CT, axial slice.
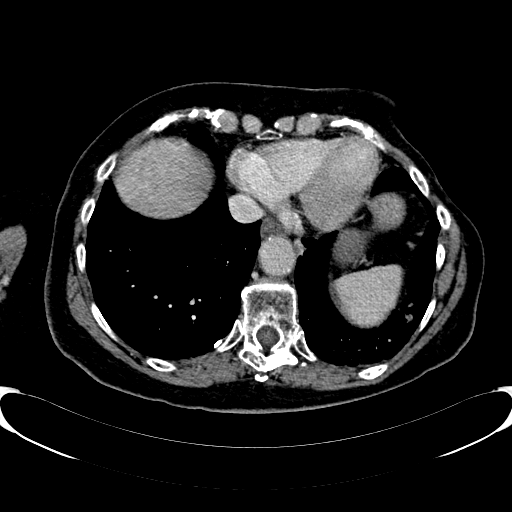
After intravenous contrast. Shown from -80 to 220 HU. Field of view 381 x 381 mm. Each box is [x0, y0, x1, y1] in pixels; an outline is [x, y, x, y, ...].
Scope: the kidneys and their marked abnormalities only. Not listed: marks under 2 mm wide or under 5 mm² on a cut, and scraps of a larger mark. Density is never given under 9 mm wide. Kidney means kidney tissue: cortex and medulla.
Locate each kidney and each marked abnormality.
This slice is less than 3 cm above the level of the kidneys and shows no kidney.